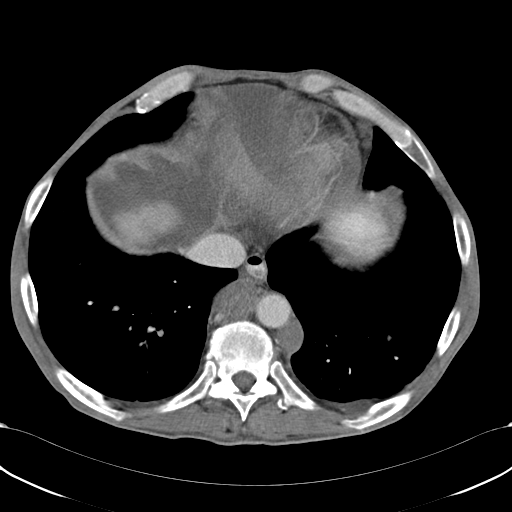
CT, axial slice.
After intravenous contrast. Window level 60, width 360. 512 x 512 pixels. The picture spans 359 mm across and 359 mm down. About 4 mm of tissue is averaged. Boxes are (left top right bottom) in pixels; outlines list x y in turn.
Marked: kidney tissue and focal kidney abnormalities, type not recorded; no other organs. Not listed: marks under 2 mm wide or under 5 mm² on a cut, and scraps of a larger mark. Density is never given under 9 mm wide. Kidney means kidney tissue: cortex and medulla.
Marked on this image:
No kidney is on this slice, which lies roughly 9 cm above the level of the kidney.